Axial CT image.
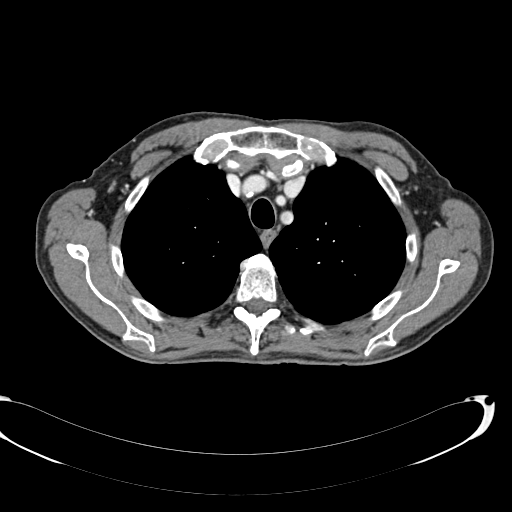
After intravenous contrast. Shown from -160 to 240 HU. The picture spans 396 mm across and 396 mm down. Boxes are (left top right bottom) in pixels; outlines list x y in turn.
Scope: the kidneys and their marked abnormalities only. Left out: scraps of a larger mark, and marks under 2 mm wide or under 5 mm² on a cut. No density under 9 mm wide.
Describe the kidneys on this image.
The slice lies above the level of the kidney, by roughly 21 cm; no kidney tissue is cut.